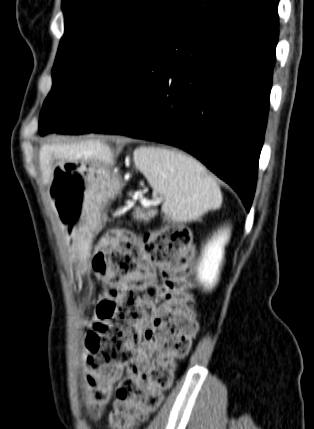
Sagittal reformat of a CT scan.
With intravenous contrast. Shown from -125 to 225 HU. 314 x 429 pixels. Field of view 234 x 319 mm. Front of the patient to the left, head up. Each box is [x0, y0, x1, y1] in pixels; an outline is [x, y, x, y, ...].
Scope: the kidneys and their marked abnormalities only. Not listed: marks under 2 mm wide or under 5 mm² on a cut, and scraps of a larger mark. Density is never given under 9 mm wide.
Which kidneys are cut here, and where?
Left kidney tissue: outline [222, 229, 227, 230, 229, 233, 229, 238, 224, 249, 224, 259, 220, 268, 220, 273, 216, 284, 212, 288, 205, 288, 197, 280, 198, 263, 205, 245].
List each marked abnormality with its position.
The left kidney shows no marked focal lesion here.